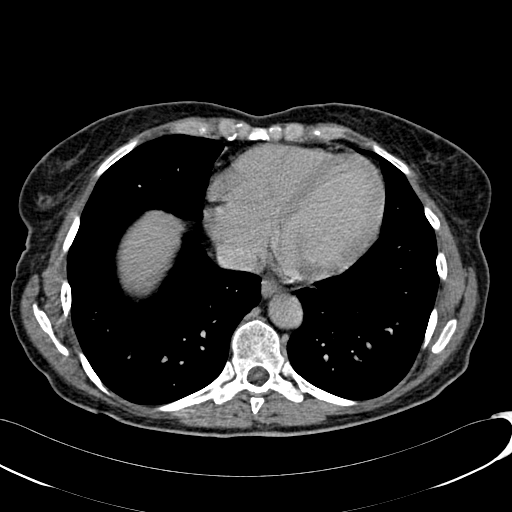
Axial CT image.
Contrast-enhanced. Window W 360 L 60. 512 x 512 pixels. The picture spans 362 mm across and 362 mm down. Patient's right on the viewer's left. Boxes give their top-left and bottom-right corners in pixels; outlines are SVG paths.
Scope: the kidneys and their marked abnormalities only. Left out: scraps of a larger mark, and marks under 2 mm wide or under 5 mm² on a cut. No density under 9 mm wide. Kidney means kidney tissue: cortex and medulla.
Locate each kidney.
This slice is roughly 5 cm above the level of the kidneys and shows no kidney.
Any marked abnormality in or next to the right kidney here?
No.
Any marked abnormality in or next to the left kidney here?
No.